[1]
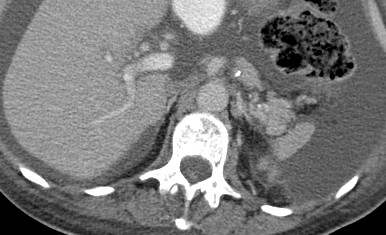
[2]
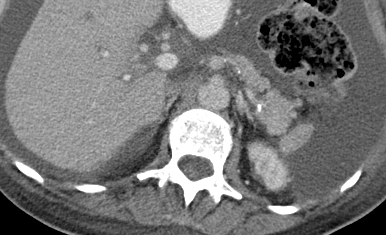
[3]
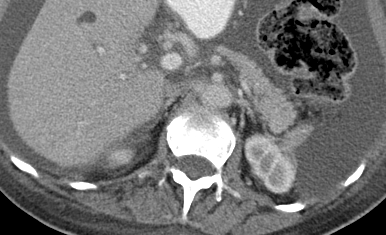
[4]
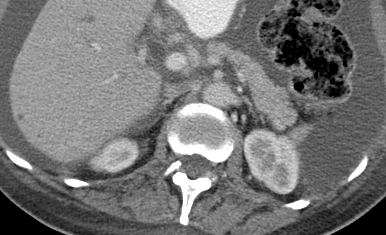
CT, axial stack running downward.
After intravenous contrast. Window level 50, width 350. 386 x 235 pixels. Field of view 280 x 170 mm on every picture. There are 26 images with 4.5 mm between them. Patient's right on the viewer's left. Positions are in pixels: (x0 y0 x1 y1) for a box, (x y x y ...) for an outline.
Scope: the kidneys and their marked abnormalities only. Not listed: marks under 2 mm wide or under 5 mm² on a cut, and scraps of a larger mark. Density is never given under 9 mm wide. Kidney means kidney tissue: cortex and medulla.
The left kidney comes into view on image 2. The right kidney comes into view on image 3. Image 2: left kidney (248 142 287 193). No lesion is marked on images 1 to 4.
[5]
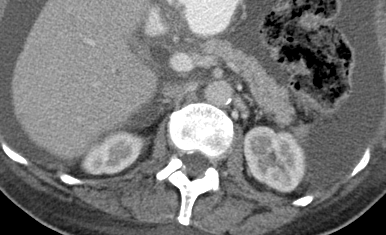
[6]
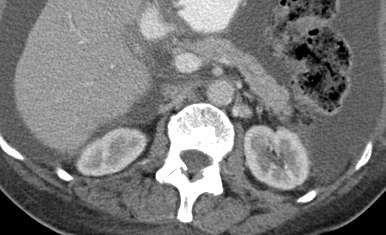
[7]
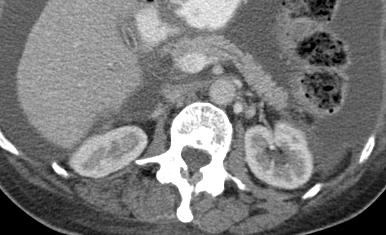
On image 6, right kidney (75 127 148 178) and left kidney (243 123 309 191). No lesion is marked on images 5 to 7.
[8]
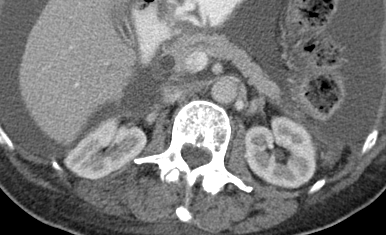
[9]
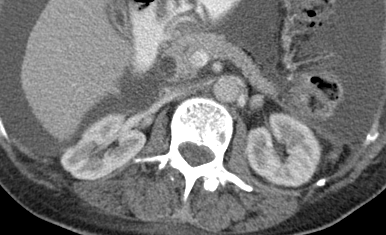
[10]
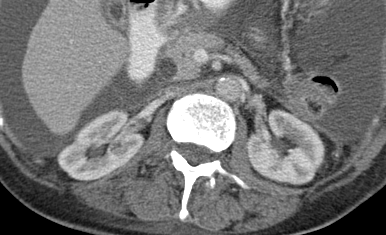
Image 9: right kidney (60 112 147 182) and left kidney (245 112 320 187). No lesion is marked on images 8 to 10.
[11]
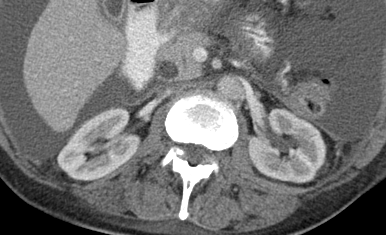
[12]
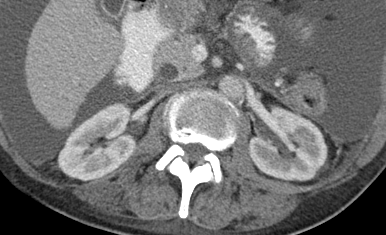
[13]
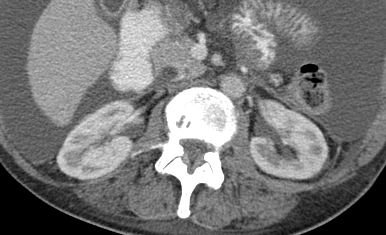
On image 11, right kidney (56 106 141 182) and left kidney (247 106 327 185). Images 11 to 13: no lesion recorded.
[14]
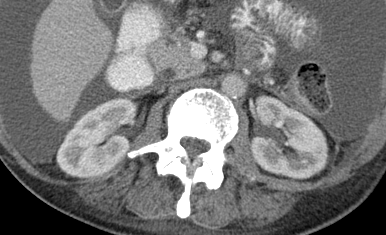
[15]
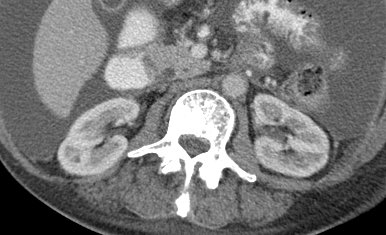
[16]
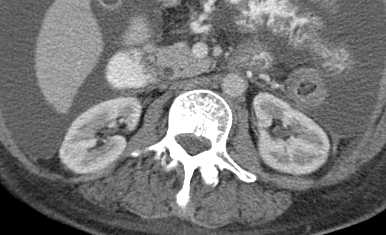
On image 14, right kidney (55 97 138 180) and left kidney (251 95 330 179). Images 14 to 16: no lesion recorded.
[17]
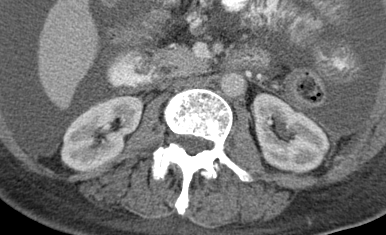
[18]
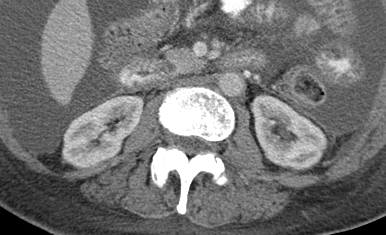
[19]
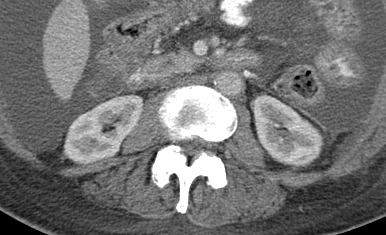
Image 17: right kidney (60 95 145 176) and left kidney (251 92 330 173). Images 17 to 19: no lesion recorded.
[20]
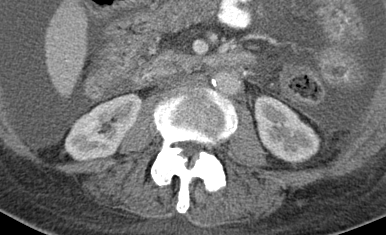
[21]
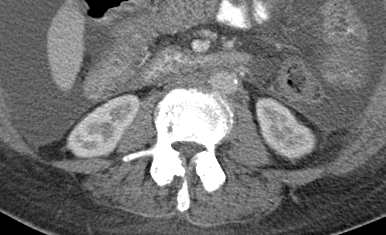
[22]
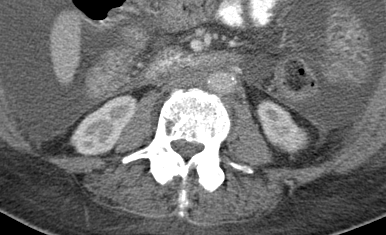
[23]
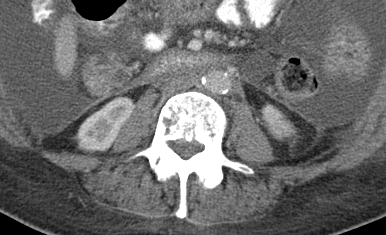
Image 21: right kidney (67 92 141 160) and left kidney (255 97 316 159). No lesion is marked on images 20 to 23. The left kidney ends on image 23.
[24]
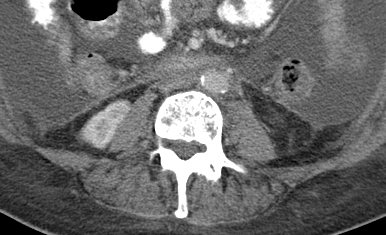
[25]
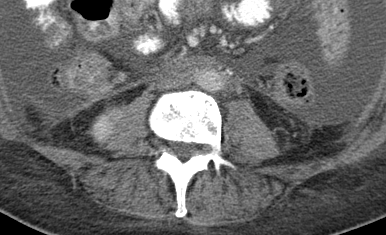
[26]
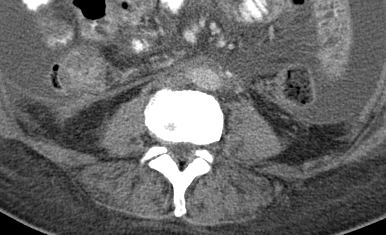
On image 24, right kidney (79 98 132 150). No lesion is marked on images 24 to 26. The right kidney ends on image 25.
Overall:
Right kidney: about 11 cm long, about 150 mL of kidney tissue, no marked lesions.
Left kidney: about 11.5 cm long, about 150 mL of kidney tissue, no marked lesions.